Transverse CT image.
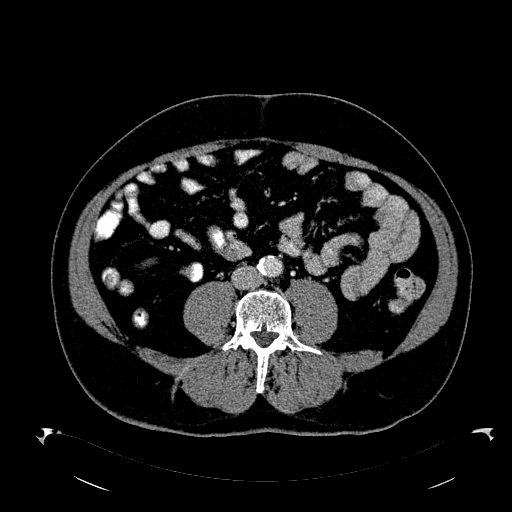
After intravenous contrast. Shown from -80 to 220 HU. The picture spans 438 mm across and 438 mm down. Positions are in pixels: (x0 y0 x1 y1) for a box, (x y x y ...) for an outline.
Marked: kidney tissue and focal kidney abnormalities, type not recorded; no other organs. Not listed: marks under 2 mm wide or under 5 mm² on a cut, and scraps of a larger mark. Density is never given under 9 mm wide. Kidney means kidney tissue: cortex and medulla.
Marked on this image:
The slice lies below the level of the kidneys, by less than 3 cm; no kidney tissue is cut.